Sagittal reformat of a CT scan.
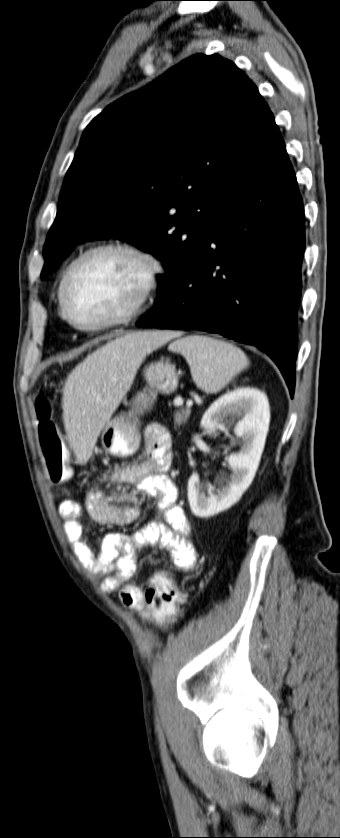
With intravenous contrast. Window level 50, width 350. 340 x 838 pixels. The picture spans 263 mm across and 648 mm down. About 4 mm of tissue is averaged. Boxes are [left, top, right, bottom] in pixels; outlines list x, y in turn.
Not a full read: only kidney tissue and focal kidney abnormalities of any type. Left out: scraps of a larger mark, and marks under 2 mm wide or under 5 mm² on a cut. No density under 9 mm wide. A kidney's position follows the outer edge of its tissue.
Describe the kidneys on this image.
Left kidney [186, 385, 272, 520].
No focal abnormality is marked in the left kidney on this image.